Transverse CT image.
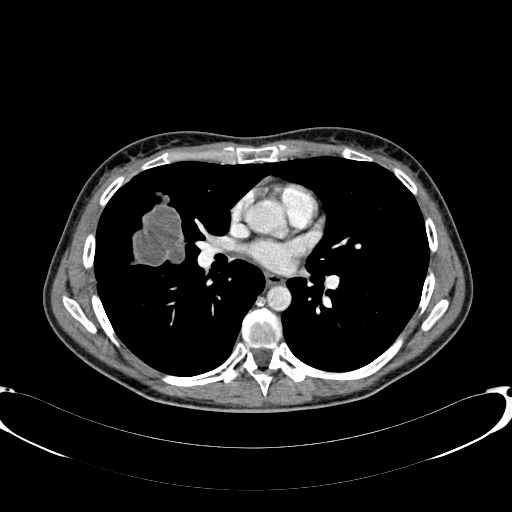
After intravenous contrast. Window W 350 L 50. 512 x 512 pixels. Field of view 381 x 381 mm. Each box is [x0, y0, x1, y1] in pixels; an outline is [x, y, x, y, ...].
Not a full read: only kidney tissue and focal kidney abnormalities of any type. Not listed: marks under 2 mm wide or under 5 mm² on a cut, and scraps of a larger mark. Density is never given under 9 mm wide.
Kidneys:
The slice lies above the level of the kidneys, by roughly 12 cm; no kidney tissue is cut.